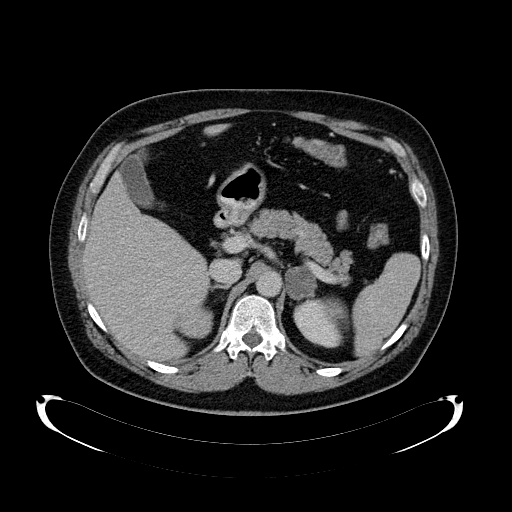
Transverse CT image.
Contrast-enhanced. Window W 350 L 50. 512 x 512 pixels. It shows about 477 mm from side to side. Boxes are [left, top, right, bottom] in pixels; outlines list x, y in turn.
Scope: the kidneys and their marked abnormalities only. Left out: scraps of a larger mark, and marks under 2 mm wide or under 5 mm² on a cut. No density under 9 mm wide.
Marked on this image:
Right kidney [178, 308, 213, 340], at the level of its upper third. The left renal parenchyma is at [292, 299, 342, 349], at the level of its upper third.
No focal abnormality is marked in either kidney on this image.